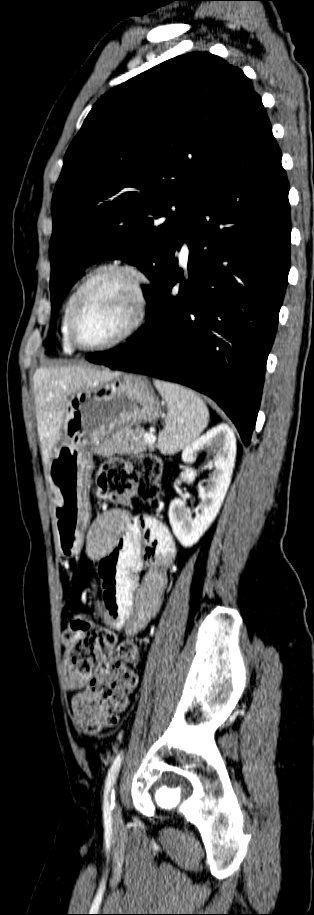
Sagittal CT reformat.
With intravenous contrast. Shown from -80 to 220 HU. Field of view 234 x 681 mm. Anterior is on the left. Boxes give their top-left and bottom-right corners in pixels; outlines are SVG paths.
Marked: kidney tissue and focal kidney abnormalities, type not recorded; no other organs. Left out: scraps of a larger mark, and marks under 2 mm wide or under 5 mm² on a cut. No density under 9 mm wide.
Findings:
The left renal parenchyma is at x1=166 y1=421 x2=237 y2=548.
No focal abnormality is marked in the left kidney on this image.